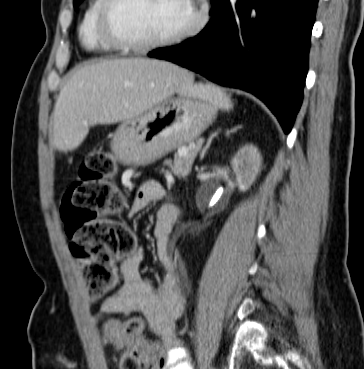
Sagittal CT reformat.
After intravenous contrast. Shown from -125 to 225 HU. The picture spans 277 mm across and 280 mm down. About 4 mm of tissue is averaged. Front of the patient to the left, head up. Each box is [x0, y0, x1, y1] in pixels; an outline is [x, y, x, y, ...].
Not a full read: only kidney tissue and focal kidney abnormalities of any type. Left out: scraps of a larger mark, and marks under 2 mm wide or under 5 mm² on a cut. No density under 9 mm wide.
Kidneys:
Left kidney tissue: [230, 143, 263, 193].
No lesion is recorded in the left kidney on this cut.